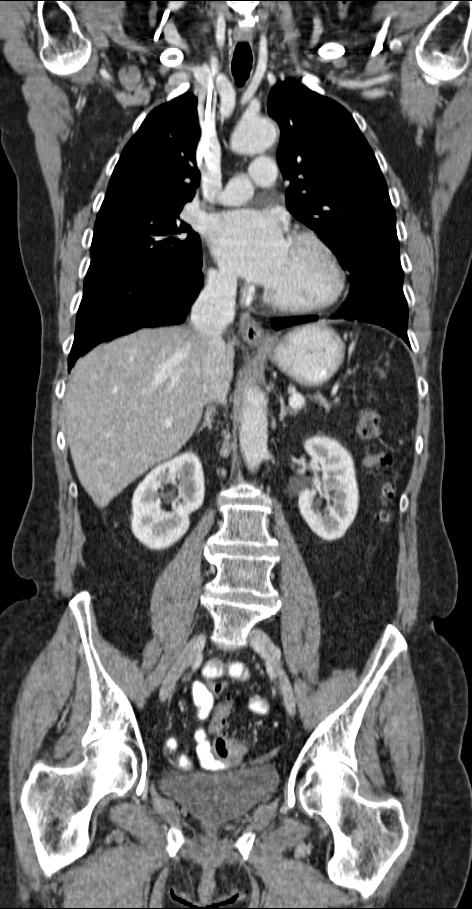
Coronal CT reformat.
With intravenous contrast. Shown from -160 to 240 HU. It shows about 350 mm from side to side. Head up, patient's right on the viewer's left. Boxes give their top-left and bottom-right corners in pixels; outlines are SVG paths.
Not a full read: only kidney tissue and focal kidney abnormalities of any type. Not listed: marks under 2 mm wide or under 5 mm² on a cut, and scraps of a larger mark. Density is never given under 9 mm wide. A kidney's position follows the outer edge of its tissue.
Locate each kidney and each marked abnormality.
Right kidney tissue: x1=129 y1=447 x2=206 y2=550. The left renal parenchyma is at x1=297 y1=433 x2=360 y2=544.
No focal abnormality is marked in either kidney on this image.